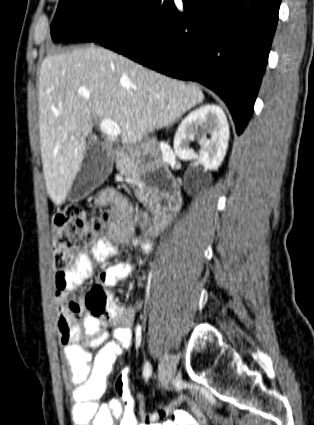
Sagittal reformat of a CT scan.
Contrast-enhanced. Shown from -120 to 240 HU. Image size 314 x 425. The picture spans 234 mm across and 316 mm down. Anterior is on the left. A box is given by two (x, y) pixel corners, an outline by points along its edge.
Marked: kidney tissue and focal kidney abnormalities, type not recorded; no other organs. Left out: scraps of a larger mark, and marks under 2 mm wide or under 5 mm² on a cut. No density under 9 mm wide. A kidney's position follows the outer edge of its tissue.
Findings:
Right kidney tissue: (172, 101)-(232, 171).
The right kidney shows no marked lesion here.